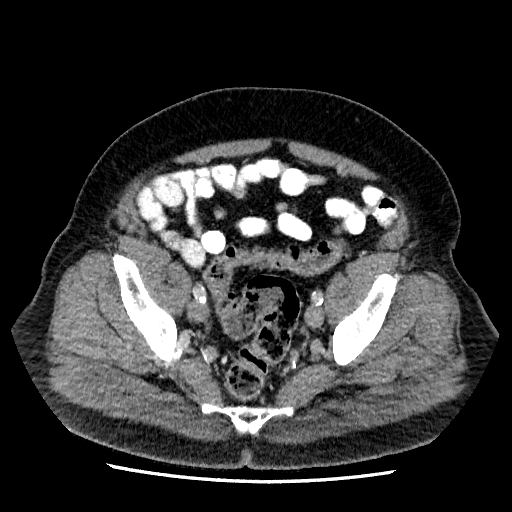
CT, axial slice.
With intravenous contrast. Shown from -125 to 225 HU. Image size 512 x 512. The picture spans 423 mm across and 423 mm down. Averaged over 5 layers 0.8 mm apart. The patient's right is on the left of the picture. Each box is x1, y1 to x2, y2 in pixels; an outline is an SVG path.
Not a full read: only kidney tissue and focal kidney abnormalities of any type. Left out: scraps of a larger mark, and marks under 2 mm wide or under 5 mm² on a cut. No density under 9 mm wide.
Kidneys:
The slice lies below the level of the kidneys, by roughly 9 cm; no kidney tissue is cut.